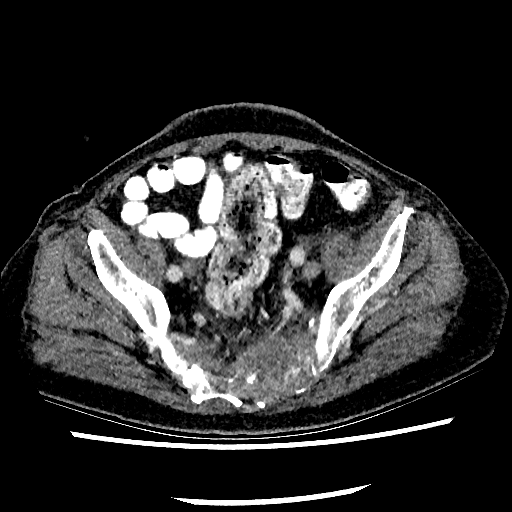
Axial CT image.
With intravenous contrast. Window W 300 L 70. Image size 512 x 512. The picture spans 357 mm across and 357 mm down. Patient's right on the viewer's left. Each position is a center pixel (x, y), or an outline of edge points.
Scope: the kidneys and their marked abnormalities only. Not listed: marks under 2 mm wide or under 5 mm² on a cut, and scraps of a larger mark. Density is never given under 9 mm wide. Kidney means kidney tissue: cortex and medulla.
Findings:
No kidney is on this slice, which lies roughly 6 cm below the level of the kidneys.